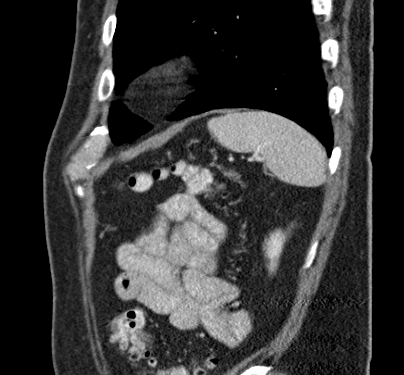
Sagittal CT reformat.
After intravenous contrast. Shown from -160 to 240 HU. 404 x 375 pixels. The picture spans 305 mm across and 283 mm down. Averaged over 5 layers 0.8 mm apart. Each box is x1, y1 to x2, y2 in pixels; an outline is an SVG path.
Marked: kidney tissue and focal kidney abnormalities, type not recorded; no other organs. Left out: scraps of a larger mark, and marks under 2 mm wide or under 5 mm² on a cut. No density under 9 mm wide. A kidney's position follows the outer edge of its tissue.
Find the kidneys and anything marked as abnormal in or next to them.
Left kidney x1=263 y1=230 x2=286 y2=273.
The left kidney shows no marked abnormality here.